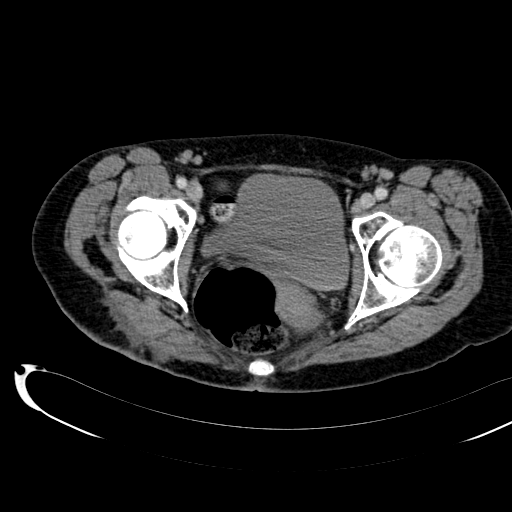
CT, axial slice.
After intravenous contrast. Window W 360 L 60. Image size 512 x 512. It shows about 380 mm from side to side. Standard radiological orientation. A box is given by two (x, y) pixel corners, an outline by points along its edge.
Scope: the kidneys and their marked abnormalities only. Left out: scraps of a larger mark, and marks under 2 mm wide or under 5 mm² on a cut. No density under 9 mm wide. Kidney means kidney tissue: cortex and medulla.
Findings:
This slice is about 19 cm below the level of the kidneys and shows no kidney.